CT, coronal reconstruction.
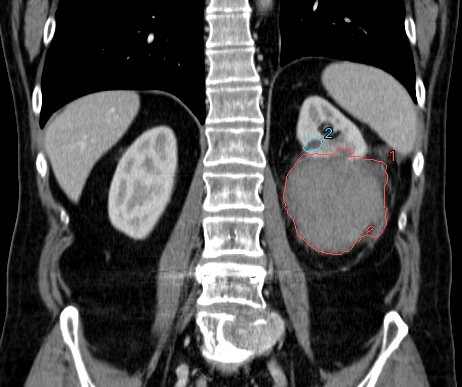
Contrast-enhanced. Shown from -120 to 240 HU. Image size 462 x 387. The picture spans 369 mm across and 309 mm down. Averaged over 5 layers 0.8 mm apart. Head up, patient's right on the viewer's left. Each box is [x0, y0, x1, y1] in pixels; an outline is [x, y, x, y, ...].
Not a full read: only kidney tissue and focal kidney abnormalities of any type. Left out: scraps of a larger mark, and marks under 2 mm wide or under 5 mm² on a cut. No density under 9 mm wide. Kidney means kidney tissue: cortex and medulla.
Right kidney tissue: outline [160, 124, 165, 124, 171, 128, 176, 138, 177, 166, 174, 185, 172, 188, 169, 202, 149, 236, 144, 239, 135, 239, 120, 231, 113, 225, 109, 215, 109, 190, 118, 163, 127, 148, 149, 128, 152, 128]. Left kidney tissue: outline [310, 96, 319, 96, 321, 98, 324, 98, 332, 105, 334, 105, 349, 120, 353, 122, 365, 141, 366, 152, 369, 157, 369, 161, 365, 162, 359, 158, 348, 158, 350, 152, 353, 151, 351, 150, 340, 150, 338, 154, 333, 156, 305, 156, 306, 150, 317, 148, 321, 144, 317, 140, 313, 139, 303, 148, 297, 136, 301, 106, 305, 99].
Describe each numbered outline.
1. The left kidney has a lesion of 88 x 87 mm.
2. Lesion of the left kidney, medial part, 13 x 8 mm.